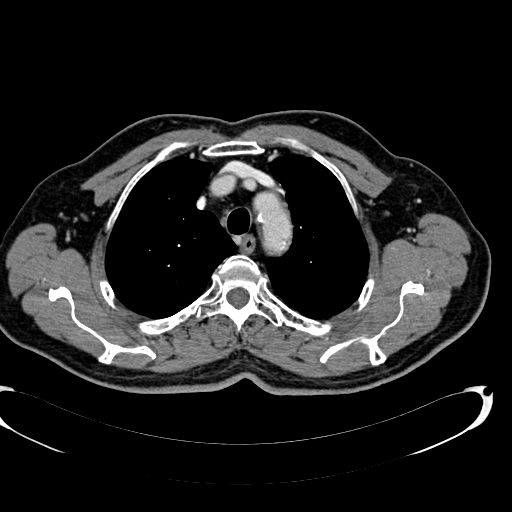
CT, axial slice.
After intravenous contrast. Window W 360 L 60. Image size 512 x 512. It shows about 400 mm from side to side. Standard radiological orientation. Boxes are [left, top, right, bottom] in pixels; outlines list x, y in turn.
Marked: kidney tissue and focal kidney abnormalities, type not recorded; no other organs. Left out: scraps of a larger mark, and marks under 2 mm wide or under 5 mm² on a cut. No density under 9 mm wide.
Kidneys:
No kidney is on this slice, which lies roughly 24 cm above the level of the kidney.